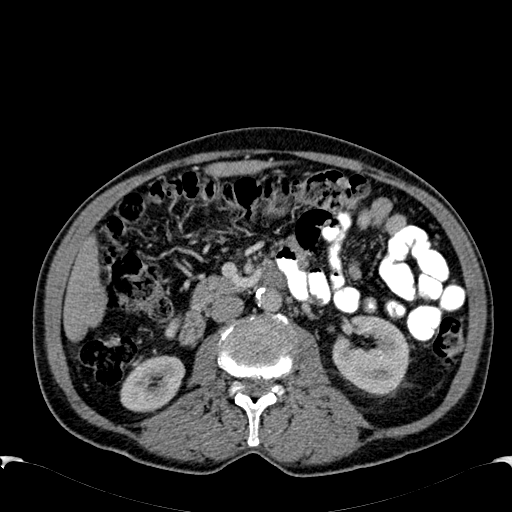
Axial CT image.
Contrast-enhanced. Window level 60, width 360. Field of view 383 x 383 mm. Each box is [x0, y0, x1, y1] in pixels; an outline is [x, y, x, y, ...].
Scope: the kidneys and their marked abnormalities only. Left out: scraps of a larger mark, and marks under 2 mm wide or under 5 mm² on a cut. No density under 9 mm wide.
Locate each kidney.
Right kidney tissue: outline [158, 357, 176, 357, 185, 366, 185, 375, 181, 380, 181, 386, 173, 398, 156, 411, 150, 413, 140, 413, 133, 411, 126, 407, 122, 402, 122, 386, 126, 379, 136, 370, 141, 363], at the level of its lower pole. Left kidney tissue: outline [357, 316, 377, 317, 386, 320, 398, 328, 404, 336, 408, 345, 407, 372, 398, 385, 388, 393, 372, 393, 357, 386, 347, 379, 342, 374, 337, 365, 335, 365, 333, 353, 334, 344, 335, 347, 336, 339, 338, 337, 345, 337, 349, 340, 352, 350, 353, 348, 361, 348, 366, 353, 371, 349, 374, 349, 377, 345, 377, 340, 375, 338, 369, 334, 362, 332, 352, 325, 352, 318].
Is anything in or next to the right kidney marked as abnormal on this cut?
No. No focal abnormality is marked in the right kidney on this image.
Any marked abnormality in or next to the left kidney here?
No. No focal abnormality is recorded in the left kidney on this cut.